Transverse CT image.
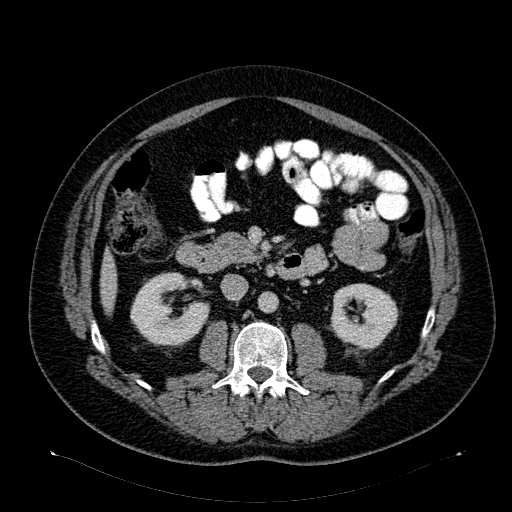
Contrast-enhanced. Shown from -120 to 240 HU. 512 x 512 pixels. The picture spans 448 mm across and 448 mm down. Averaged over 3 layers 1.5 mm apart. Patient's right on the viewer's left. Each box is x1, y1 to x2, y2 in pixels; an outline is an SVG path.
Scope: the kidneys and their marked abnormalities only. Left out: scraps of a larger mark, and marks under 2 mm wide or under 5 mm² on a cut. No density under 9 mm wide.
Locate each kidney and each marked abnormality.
Right kidney tissue: outline M165 273H180L184 277L182 285L178 289L171 290L166 293L162 298V305L174 316L179 317L183 311L194 302L204 303L208 306L207 318L198 332L182 344L167 345L154 342L141 332L131 320V308L138 292L147 282Z; the slice crosses its mid portion. Left kidney tissue: outline M354 284H369L372 285L370 287H371H377L375 289L387 295L397 311V318L392 329L386 337L375 347H361L346 341L338 335L333 325L335 294H337L343 288Z.
No focal abnormality is recorded in either kidney on this cut.